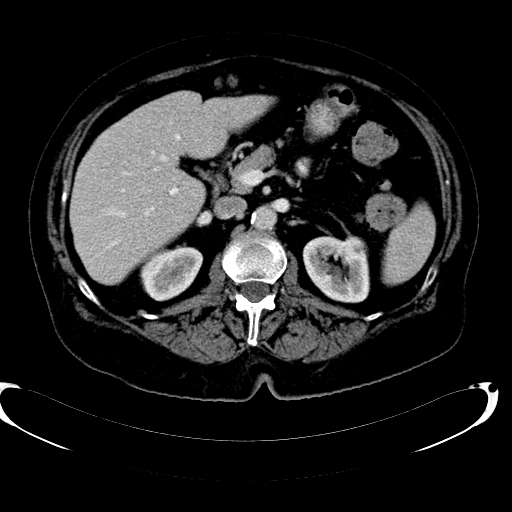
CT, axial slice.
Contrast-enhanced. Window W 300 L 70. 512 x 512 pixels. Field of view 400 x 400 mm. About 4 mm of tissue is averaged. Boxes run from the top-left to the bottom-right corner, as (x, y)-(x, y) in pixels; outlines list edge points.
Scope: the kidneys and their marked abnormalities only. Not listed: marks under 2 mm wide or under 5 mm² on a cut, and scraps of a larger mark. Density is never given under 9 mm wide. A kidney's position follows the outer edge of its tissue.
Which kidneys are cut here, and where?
Right kidney tissue: (139, 245)-(205, 303), cut through its upper third. Left kidney tissue: (301, 234)-(372, 305), at the level of its upper third.
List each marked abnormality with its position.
- Left renal focal lesion, at (355, 248)-(362, 253); seen only at its margin on this cut.
The right kidney shows no marked focal lesion here.